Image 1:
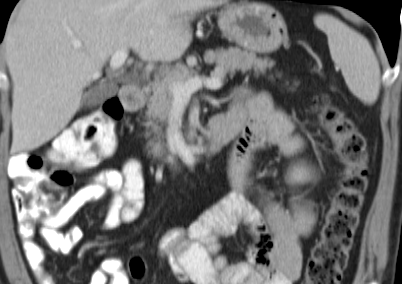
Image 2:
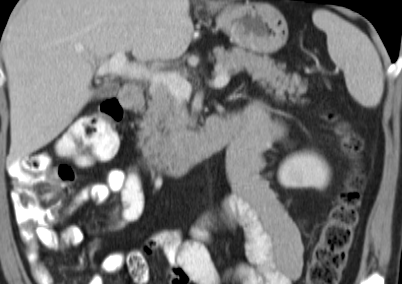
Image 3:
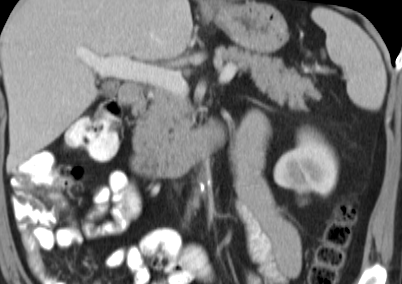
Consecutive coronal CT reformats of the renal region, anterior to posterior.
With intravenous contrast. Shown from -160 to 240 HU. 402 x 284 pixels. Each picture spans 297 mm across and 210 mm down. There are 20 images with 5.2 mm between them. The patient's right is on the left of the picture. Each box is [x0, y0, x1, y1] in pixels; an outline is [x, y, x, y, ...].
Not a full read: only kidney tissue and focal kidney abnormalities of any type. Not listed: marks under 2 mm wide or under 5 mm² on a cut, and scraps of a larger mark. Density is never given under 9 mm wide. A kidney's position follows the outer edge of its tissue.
The left kidney comes into view on image 1. On image 3, left kidney [272, 128, 339, 198]. The left kidney shows a lesion that goes on past image 3.
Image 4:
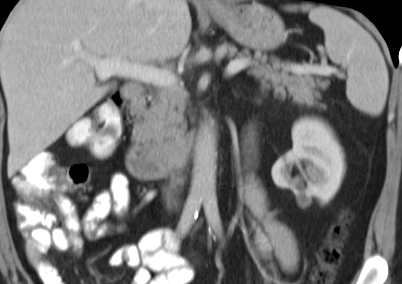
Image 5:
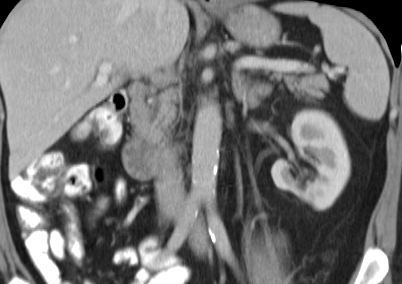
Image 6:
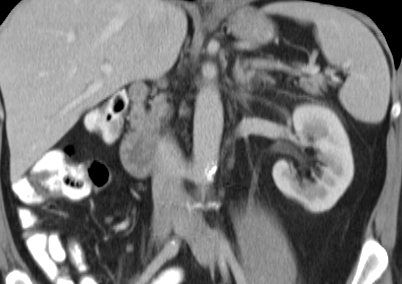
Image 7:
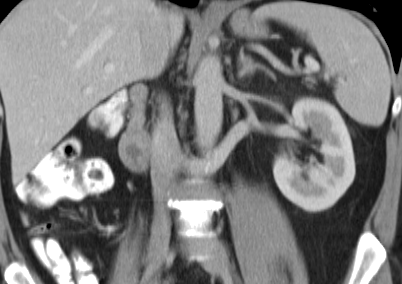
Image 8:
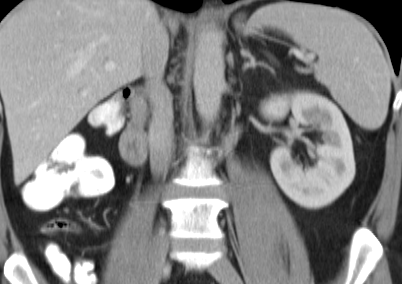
Image 7: left kidney [271, 96, 357, 215]. 22 x 11 mm lesion of the left kidney, anteromedial lower pole, on images 3 to 4, widest on image 4 at [295, 178, 312, 210]; about 30 HU inside, hypodense to the adjacent parenchyma (75 HU).
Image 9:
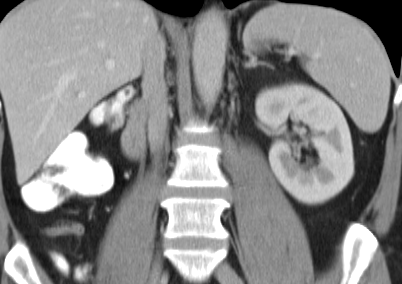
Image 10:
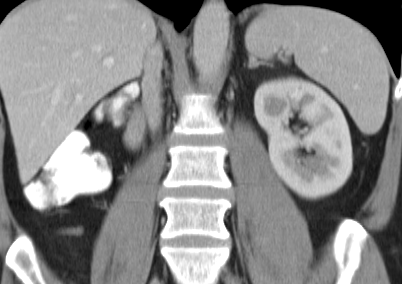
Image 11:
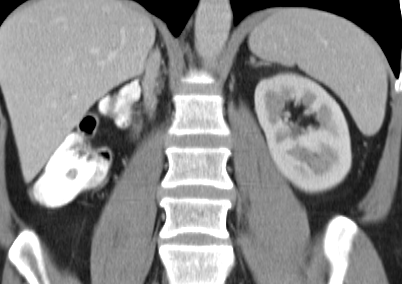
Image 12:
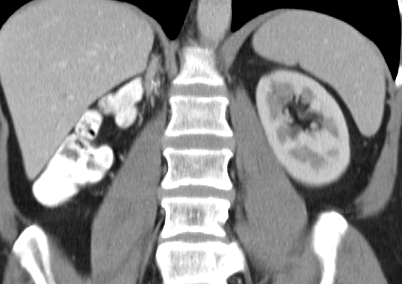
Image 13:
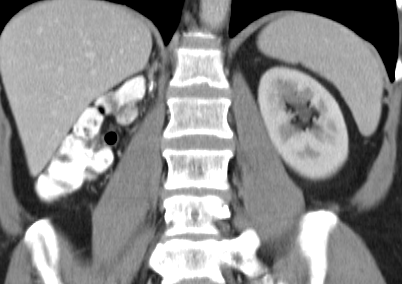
On image 13, left kidney [256, 67, 350, 181].
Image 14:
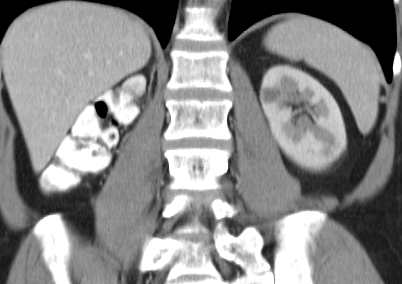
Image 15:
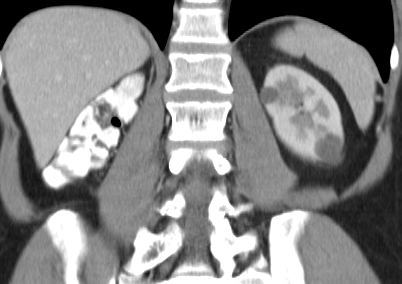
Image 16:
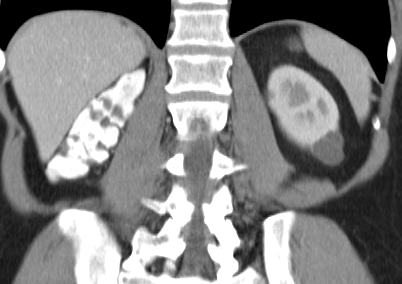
Image 16: left kidney outline [280, 65, 295, 65, 298, 69, 307, 73, 317, 81, 333, 97, 336, 102, 339, 112, 338, 131, 329, 131, 324, 137, 318, 140, 311, 149, 294, 142, 285, 133, 276, 115, 268, 105, 270, 98, 270, 92, 267, 87, 269, 80, 272, 77, 273, 72, 276, 71]. Lesion of the left kidney, medial upper pole, 17 x 14 mm, on images 14 to 16, widest on image 15 at outline [264, 87, 279, 87, 282, 90, 282, 97, 279, 101, 275, 103, 264, 104, 261, 101, 260, 98, 260, 90]; about 20 HU inside, lower than the kidney tissue beside it (about 100 HU). Another lesion on the left continues beyond image 16.
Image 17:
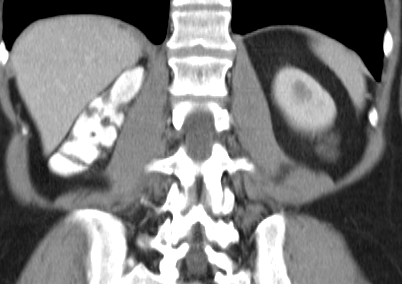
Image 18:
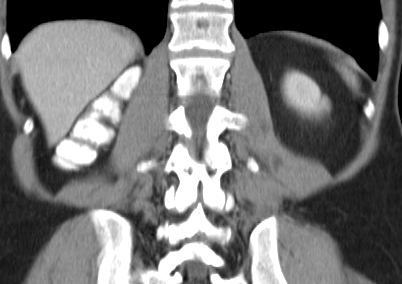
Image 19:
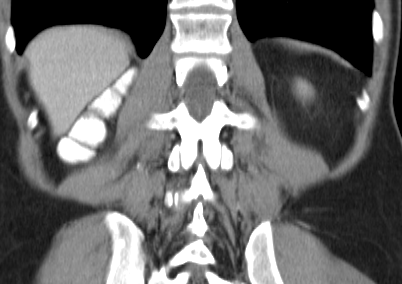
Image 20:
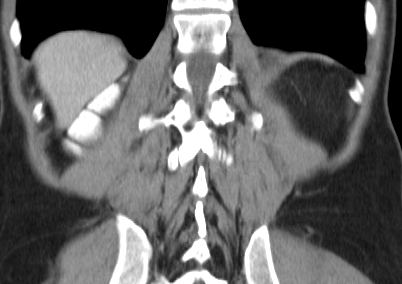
On image 19, left kidney [294, 81, 315, 98]. 27 x 24 mm lesion of the left kidney, posterior mid portion, on images 14 to 17, widest on image 16 at outline [329, 130, 332, 130, 334, 132, 339, 132, 342, 136, 344, 143, 344, 146, 342, 148, 342, 151, 345, 155, 343, 161, 337, 166, 329, 166, 325, 164, 320, 161, 313, 154, 313, 144]; attenuation near 20 HU, close to water in density. The left kidney ends on image 19.
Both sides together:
There is no right kidney.
Left kidney: about 12.5 cm long, about 240 mL of kidney tissue, three marked lesions seen on these images.